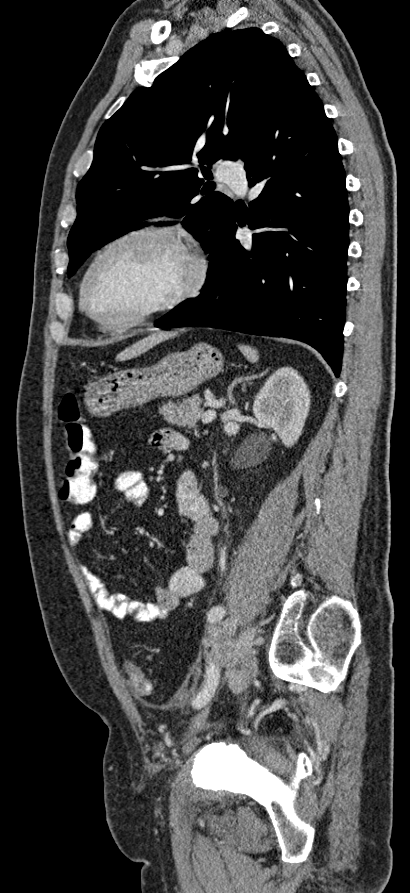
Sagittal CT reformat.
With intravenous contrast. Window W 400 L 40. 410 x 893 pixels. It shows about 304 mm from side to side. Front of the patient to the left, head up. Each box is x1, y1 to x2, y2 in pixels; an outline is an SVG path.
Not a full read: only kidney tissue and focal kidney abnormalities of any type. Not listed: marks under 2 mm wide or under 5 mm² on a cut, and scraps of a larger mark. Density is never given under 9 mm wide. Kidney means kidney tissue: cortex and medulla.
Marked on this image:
Left kidney tissue: outline M280 368H292L296 371L303 379L309 392V408L303 426V430L296 442L291 446L284 444L275 431L266 425L262 424L256 418L253 411L254 400L261 388L268 378Z.
No focal abnormality is marked in the left kidney on this image.